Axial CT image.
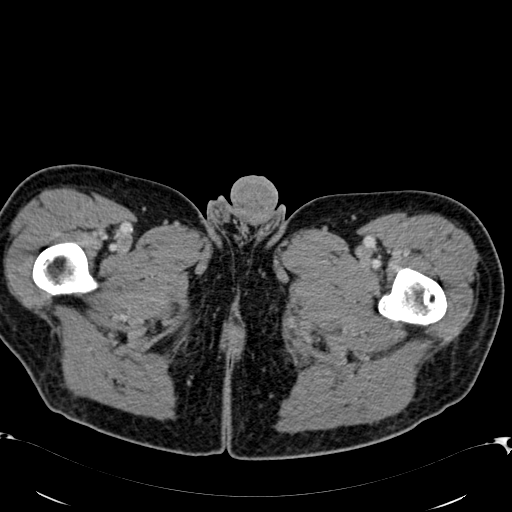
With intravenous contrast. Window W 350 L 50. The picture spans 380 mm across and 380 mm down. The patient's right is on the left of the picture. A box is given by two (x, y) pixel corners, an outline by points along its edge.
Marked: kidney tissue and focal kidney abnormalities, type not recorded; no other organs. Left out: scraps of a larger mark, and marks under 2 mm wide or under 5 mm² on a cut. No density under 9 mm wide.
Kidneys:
No kidney is on this slice, which lies roughly 18 cm below the level of the kidneys.